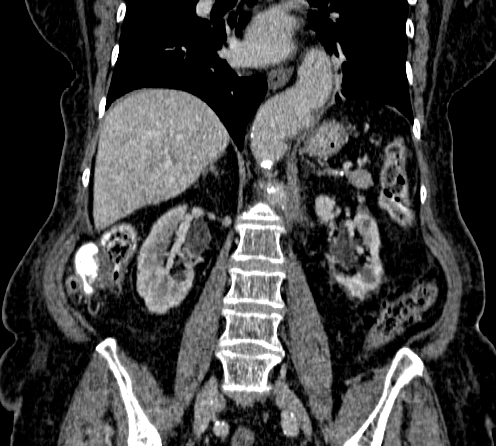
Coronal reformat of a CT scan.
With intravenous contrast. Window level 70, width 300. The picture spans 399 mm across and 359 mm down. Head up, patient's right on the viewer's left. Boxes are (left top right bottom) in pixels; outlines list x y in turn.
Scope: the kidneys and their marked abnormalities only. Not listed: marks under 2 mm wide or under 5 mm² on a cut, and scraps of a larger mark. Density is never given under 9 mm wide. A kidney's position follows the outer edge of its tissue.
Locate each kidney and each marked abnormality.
The right renal parenchyma is at (135 203 196 317). Left kidney tissue: in two parts, outline (319 196 326 196 328 198 331 198 334 201 333 216 329 220 322 220 318 216 316 209 316 201) and outline (358 212 366 212 375 220 377 224 380 239 379 260 383 268 377 287 373 291 370 291 365 296 365 298 355 298 350 294 350 292 345 287 338 283 335 277 335 274 339 272 339 274 344 278 350 278 352 276 355 276 358 272 364 276 364 281 368 283 374 282 371 270 368 267 364 266 364 263 370 259 369 251 367 248 363 246 362 238 354 229 353 220 354 216).
The right kidney has a lesion of 0.9 x 0.7 cm, medial part, at (174 271 187 282).
0.6 x 0.4 cm lesion of the left kidney, at (329 267 339 275).
0.9 x 0.5 cm lesion of the left kidney, lateral part, at (357 206 370 214).
1.5 x 1.0 cm lesion of the left kidney, lower pole, at (358 266 376 284); average density 30 HU, lower than the kidney tissue beside it (about 110 HU).
Lesion of the left kidney, 0.8 x 0.6 cm, at (362 219 373 228).